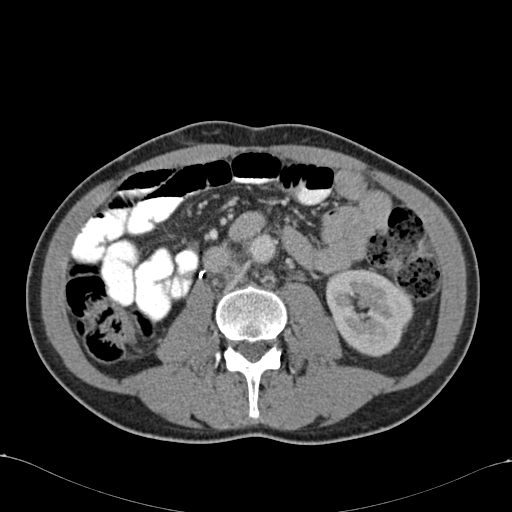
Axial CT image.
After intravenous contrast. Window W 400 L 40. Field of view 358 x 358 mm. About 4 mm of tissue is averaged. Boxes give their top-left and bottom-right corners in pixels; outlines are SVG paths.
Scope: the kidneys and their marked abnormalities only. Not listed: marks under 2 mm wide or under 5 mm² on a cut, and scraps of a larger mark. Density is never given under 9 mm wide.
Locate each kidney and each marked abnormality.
The right kidney is absent. Left kidney tissue: x1=324 y1=268 x2=415 y2=358, at the level of its lower pole.
No focal abnormality is marked in the left kidney on this image.